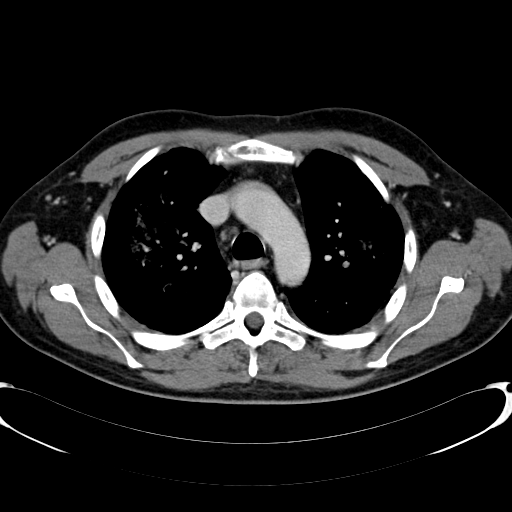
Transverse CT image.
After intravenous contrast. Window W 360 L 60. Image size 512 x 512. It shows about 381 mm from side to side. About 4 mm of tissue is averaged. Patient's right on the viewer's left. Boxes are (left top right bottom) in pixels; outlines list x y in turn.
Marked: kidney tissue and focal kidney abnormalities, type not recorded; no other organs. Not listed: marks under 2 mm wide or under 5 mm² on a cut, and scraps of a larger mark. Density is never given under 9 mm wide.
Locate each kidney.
The slice lies above the level of the kidneys, by roughly 17 cm; no kidney tissue is cut.
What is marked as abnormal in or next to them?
None.